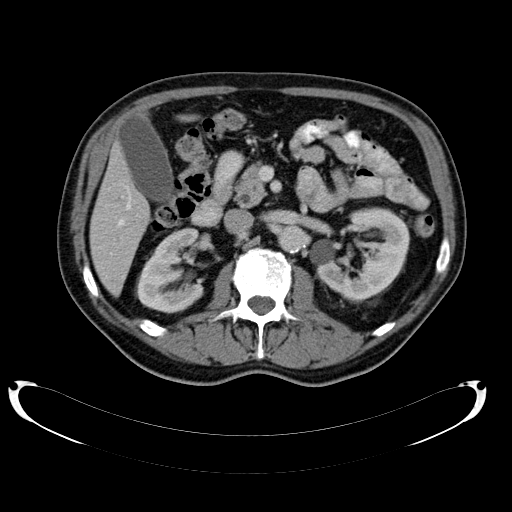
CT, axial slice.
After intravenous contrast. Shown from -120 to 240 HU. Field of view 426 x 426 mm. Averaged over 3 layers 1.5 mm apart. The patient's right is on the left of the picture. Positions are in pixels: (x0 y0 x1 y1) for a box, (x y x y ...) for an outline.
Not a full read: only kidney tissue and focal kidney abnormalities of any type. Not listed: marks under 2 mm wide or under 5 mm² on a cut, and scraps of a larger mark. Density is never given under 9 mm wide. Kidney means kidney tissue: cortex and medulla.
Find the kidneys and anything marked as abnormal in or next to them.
Right kidney tissue: (135 226 205 315); the slice crosses its interpolar region. Left kidney tissue: outline (372 209 386 209 398 216 406 226 407 231 409 233 409 245 403 263 395 279 386 288 372 297 367 299 353 300 344 297 331 288 321 277 318 266 325 265 333 261 345 274 352 279 357 278 362 274 364 265 373 253 379 248 384 240 384 237 382 231 376 226 357 227 352 224 351 217 359 211).
24 mm abnormality of the left kidney, medial part, at (307 237 336 267); mean about 15 HU, near water density.
No abnormality is recorded in the right kidney on this cut.